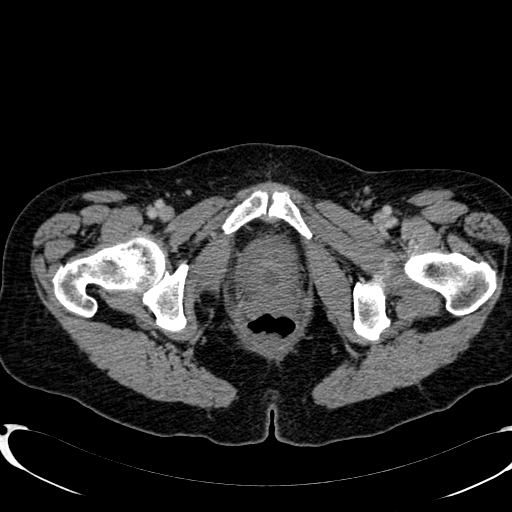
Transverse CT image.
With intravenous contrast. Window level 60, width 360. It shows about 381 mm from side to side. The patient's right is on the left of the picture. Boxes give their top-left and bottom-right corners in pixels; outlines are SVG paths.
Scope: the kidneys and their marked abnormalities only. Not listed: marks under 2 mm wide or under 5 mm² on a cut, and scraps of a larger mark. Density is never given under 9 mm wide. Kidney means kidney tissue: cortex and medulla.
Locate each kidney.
The slice lies below the level of the kidneys, by about 18 cm; no kidney tissue is cut.
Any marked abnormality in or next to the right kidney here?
No.
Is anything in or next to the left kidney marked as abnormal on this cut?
No.